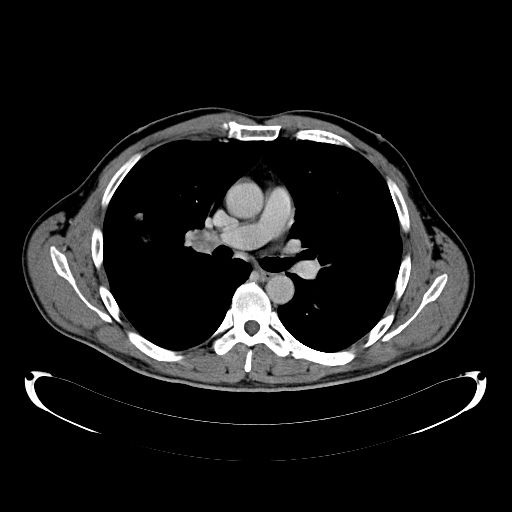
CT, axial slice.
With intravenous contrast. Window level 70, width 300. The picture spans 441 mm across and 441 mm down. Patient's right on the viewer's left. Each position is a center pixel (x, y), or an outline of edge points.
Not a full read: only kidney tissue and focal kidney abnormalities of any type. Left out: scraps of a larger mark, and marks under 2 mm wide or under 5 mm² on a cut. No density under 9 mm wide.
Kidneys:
No kidney is on this slice, which lies roughly 17 cm above the level of the kidneys.